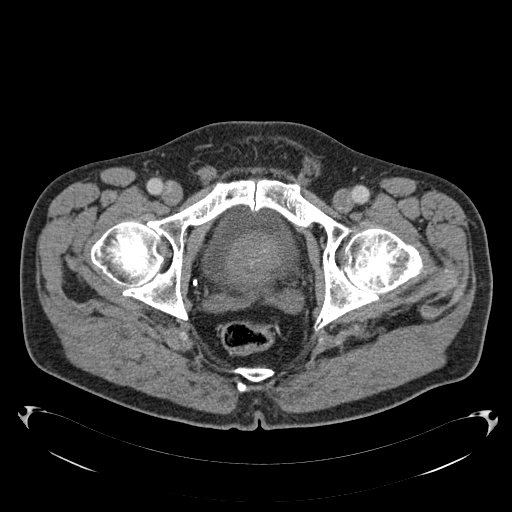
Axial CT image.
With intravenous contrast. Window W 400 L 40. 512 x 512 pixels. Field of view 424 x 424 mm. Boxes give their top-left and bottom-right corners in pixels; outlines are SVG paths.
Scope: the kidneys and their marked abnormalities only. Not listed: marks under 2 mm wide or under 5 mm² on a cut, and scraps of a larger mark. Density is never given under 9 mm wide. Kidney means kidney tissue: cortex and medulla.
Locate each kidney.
No kidney is on this slice, which lies about 18 cm below the level of the kidney.
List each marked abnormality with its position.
None.